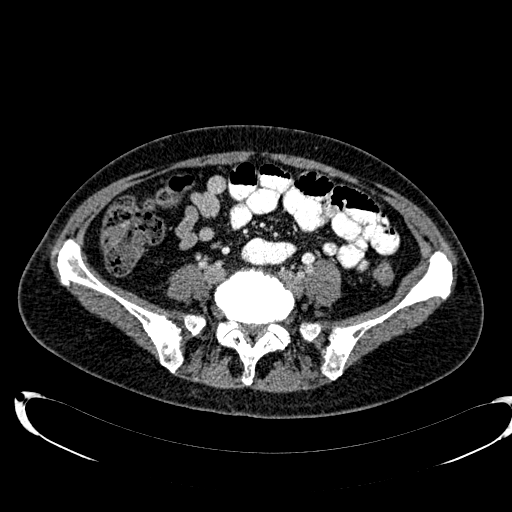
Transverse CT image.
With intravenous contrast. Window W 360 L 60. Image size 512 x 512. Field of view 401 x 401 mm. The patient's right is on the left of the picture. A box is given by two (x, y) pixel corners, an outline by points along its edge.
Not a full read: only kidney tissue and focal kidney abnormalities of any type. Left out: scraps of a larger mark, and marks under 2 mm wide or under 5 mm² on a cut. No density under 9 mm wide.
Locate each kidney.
No kidney is on this slice, which lies less than 3 cm below the level of the kidneys.
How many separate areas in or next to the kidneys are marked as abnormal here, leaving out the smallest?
None.